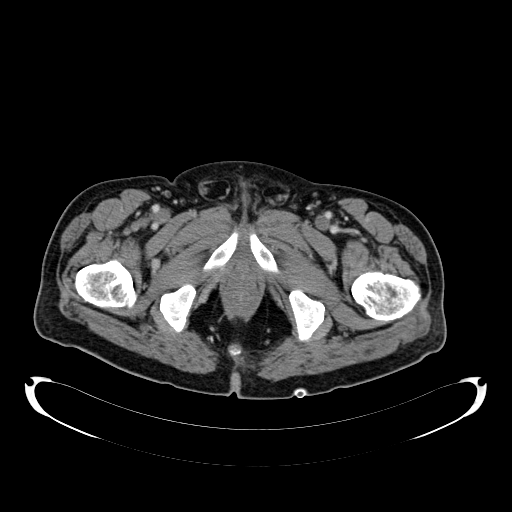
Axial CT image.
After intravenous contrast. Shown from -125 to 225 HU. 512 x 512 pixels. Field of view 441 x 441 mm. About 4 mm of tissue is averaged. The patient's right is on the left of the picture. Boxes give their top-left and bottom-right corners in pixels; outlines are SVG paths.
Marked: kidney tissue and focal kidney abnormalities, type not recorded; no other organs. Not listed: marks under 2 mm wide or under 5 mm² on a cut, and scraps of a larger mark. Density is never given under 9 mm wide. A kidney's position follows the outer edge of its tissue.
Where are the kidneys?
No kidney is on this slice, which lies roughly 16 cm below the level of the kidneys.
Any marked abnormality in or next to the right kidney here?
No.
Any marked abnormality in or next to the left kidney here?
No.